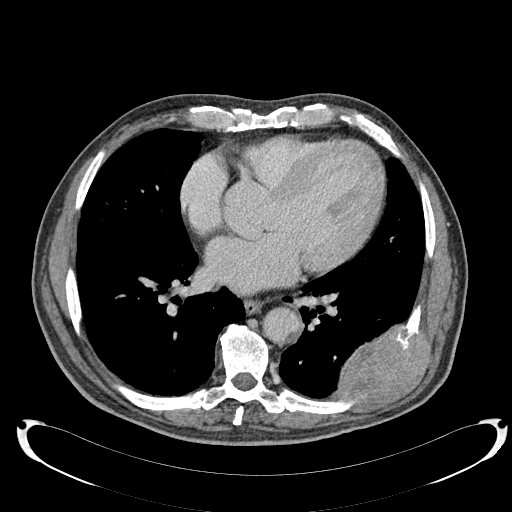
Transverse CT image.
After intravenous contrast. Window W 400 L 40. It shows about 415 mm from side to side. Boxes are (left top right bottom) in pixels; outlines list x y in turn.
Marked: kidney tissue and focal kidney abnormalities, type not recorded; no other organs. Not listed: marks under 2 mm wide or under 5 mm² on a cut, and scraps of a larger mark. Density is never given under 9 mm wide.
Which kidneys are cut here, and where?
The slice lies above the level of the kidneys, by about 13 cm; no kidney tissue is cut.
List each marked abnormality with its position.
None.